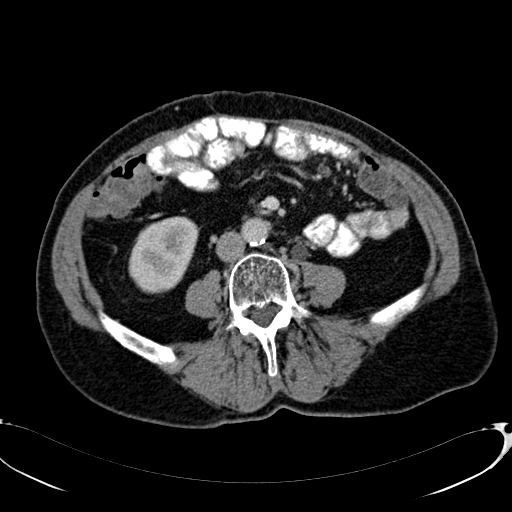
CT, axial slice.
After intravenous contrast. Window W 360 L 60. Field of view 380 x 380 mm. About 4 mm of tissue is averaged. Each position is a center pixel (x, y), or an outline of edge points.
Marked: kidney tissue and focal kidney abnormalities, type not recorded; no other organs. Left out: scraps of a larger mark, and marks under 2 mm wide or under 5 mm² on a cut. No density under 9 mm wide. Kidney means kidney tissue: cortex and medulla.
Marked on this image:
Right kidney tissue: outline (181, 216) (186, 217) (190, 220) (195, 225) (198, 233) (196, 245) (188, 264) (188, 269) (181, 280) (170, 289) (162, 290) (156, 293) (148, 293) (143, 290) (133, 280) (130, 271) (129, 261) (137, 244) (137, 241) (141, 236) (141, 233) (150, 225) (160, 222) (160, 220) (168, 220) (169, 220) (167, 218). No left kidney on this image.
No focal abnormality is marked in the right kidney on this image.